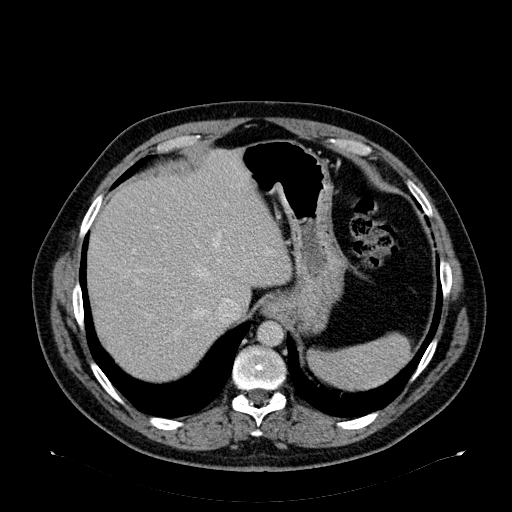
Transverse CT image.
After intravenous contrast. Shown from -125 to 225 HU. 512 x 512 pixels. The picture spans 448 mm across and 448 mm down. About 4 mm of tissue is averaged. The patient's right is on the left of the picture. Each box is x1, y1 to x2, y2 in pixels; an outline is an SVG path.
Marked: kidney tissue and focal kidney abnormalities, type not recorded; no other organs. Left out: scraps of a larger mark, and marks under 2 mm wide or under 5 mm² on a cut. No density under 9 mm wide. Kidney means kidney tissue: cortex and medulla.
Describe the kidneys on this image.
The slice lies above the level of the kidneys, by roughly 4 cm; no kidney tissue is cut.